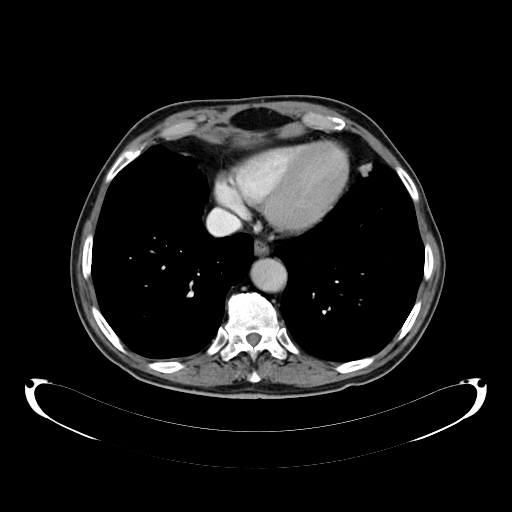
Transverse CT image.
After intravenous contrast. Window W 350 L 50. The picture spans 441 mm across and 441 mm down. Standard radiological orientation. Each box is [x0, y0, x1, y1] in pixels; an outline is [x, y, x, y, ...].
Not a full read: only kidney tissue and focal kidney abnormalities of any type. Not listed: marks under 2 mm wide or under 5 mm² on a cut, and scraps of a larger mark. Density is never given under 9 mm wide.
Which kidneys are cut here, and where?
The slice lies above the level of the kidneys, by roughly 5 cm; no kidney tissue is cut.
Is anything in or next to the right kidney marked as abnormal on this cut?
No.
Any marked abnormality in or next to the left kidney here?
No.